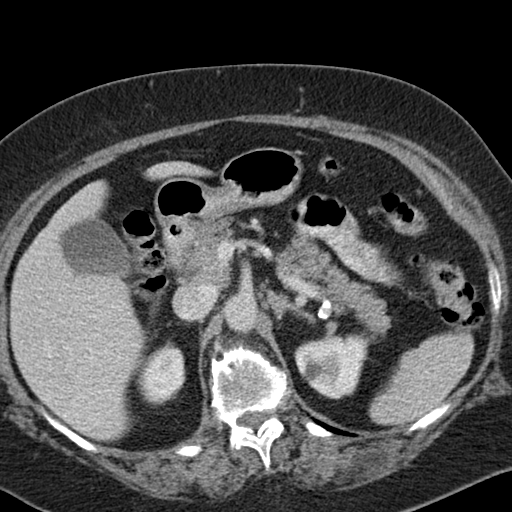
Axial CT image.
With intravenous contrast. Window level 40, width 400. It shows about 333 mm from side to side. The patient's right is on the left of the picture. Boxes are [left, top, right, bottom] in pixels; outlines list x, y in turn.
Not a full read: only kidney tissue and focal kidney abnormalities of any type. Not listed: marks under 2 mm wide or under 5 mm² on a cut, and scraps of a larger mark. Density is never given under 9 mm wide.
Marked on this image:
The right renal parenchyma is at [136, 344, 187, 405]; the slice crosses its upper third. Left kidney tissue: outline [355, 335, 363, 335, 366, 338, 367, 346, 366, 360, 363, 362, 363, 366, 361, 367, 360, 378, 358, 379, 358, 384, 355, 388, 355, 391, 352, 394, 344, 395, 340, 398, 326, 397, 325, 395, 320, 394, 316, 389, 314, 389, 311, 386, 310, 382, 320, 375, 322, 368, 316, 362, 310, 361, 306, 366, 305, 373, 301, 374, 298, 371, 297, 361, 295, 360, 295, 352, 297, 351, 298, 347, 301, 344, 308, 343, 309, 341, 322, 340, 323, 338, 329, 338, 330, 340, 346, 340, 347, 338, 354, 337]; the slice crosses its upper third.
| Finding and side | Description | Size on this cut | Attenuation | Position |
|---|---|---|---|---|
| focal lesion, left kidney | medial part | 15 mm | about 20 HU inside, close to water in density | [302, 360, 323, 384] |
No focal lesion is recorded in the right kidney on this cut.